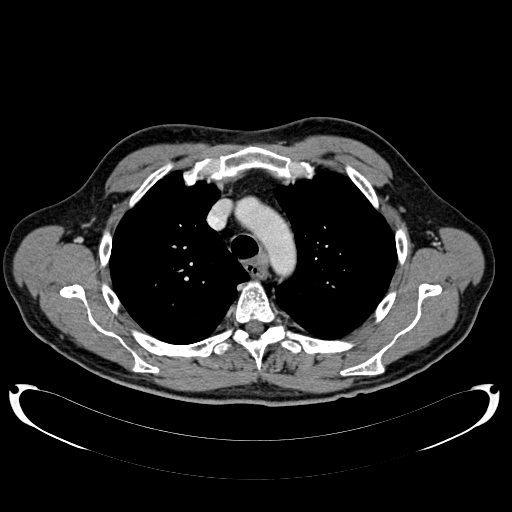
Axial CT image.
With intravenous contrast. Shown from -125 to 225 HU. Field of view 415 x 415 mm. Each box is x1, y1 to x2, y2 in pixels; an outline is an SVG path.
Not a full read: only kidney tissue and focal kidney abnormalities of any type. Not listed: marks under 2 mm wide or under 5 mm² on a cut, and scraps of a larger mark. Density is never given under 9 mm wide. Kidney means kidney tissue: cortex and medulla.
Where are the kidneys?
This slice is roughly 19 cm above the level of the kidneys and shows no kidney.
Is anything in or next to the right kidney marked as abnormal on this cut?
No.
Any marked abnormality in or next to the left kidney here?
No.